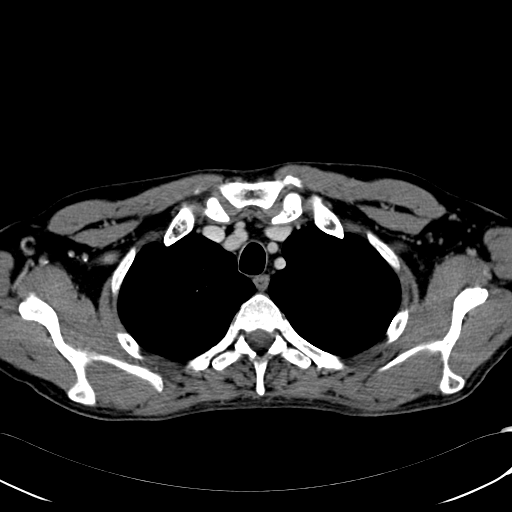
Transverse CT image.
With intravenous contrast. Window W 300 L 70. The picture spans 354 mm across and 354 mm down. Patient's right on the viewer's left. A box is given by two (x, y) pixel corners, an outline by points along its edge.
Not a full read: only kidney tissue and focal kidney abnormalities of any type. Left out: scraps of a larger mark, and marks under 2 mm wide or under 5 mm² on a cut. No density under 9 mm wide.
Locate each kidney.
This slice is roughly 26 cm above the level of the kidneys and shows no kidney.
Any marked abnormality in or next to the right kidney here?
No.
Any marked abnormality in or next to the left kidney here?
No.